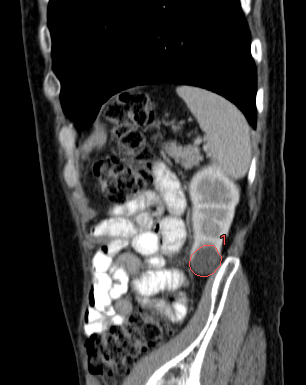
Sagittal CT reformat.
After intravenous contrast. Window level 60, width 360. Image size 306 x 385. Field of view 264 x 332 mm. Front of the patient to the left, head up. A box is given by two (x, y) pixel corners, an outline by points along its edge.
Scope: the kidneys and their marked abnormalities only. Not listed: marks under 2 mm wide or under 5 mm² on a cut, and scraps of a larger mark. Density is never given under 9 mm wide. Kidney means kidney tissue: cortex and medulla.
Left kidney tissue: outline (207, 166) (215, 167) (235, 182) (239, 188) (239, 202) (235, 208) (233, 220) (221, 248) (220, 255) (212, 247) (205, 247) (191, 256) (191, 247) (194, 240) (194, 236) (191, 221) (192, 203) (189, 193) (189, 183) (192, 177) (198, 171).
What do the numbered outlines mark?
1. 27 mm focal lesion of the left kidney, lower pole, average density 15 HU, near water density, lower than the kidney tissue beside it (about 125 HU).